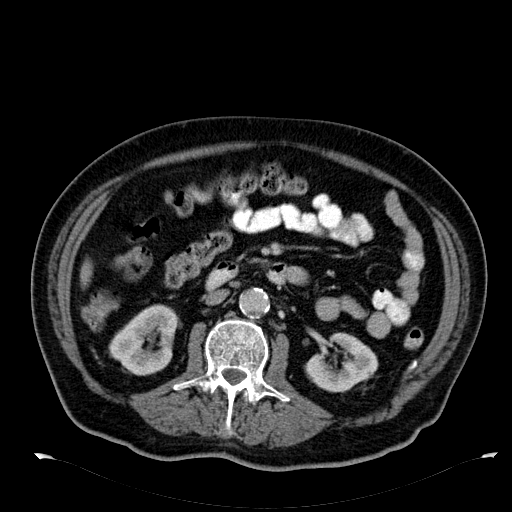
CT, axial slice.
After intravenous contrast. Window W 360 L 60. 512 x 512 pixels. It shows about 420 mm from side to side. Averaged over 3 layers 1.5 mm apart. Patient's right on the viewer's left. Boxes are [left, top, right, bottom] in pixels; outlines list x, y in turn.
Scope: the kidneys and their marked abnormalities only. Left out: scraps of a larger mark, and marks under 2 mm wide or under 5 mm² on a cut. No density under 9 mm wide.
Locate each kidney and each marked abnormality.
Right kidney [108, 303, 179, 376]. Left kidney tissue: [304, 331, 380, 393].
- Left renal focal lesion, at [367, 372, 373, 378]; seen only at its margin on this cut.
The right kidney shows no marked focal lesion here.